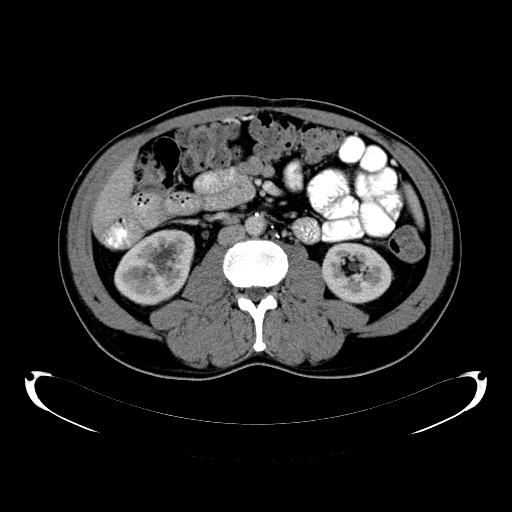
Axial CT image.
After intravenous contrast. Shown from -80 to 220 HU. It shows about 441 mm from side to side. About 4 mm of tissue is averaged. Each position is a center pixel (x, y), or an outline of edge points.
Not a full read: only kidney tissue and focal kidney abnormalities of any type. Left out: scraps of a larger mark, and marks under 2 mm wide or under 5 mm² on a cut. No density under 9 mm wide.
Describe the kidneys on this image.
Right kidney tissue: outline (162, 230) (179, 230) (187, 233) (193, 239) (194, 242) (193, 260) (188, 269) (187, 276) (182, 288) (174, 296) (158, 304) (139, 304) (125, 296) (119, 288) (116, 287) (114, 277) (121, 261) (134, 245) (146, 237). Left kidney tissue: outline (342, 243) (361, 244) (373, 248) (387, 261) (391, 269) (392, 280) (389, 288) (380, 297) (376, 298) (373, 301) (365, 303) (351, 303) (341, 300) (327, 286) (323, 274) (325, 255) (332, 246).
- Right renal lesion, at center (137, 277); seen only at its margin on this cut.
No lesion is recorded in the left kidney on this cut.